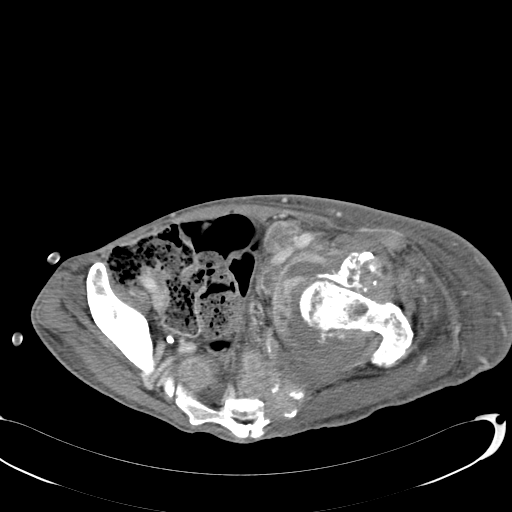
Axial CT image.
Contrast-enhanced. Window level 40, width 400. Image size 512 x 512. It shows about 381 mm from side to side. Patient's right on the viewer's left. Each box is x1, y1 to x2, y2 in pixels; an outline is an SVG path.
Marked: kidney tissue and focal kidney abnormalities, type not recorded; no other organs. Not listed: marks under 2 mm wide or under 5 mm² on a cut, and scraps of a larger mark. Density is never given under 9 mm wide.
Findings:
This slice is about 8 cm below the level of the kidney and shows no kidney.